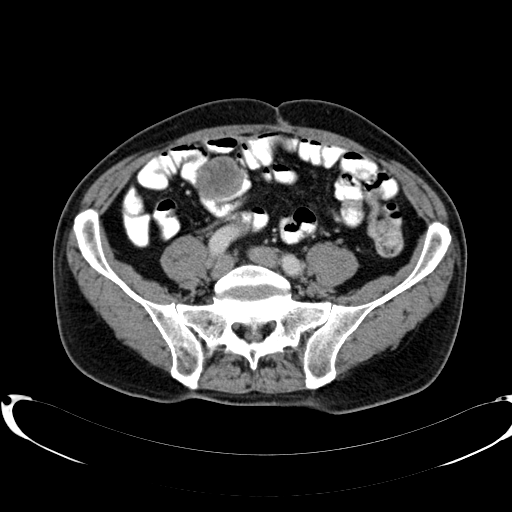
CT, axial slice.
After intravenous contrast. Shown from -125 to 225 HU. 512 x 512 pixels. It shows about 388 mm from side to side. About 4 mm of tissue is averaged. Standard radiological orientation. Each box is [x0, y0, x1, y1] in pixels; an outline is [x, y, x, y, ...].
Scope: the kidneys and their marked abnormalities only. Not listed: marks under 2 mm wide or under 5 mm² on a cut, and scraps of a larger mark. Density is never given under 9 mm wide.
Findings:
No kidney is on this slice, which lies about 5 cm below the level of the kidneys.